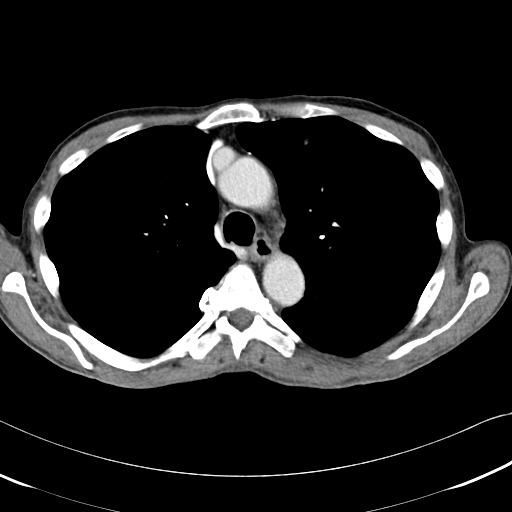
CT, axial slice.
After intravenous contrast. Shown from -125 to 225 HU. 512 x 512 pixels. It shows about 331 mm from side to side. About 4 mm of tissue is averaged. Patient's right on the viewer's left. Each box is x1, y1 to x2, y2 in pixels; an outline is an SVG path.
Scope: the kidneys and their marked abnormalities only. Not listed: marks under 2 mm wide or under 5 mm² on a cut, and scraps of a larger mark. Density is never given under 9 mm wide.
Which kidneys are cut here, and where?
This slice is about 15 cm above the level of the kidneys and shows no kidney.
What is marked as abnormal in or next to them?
None.